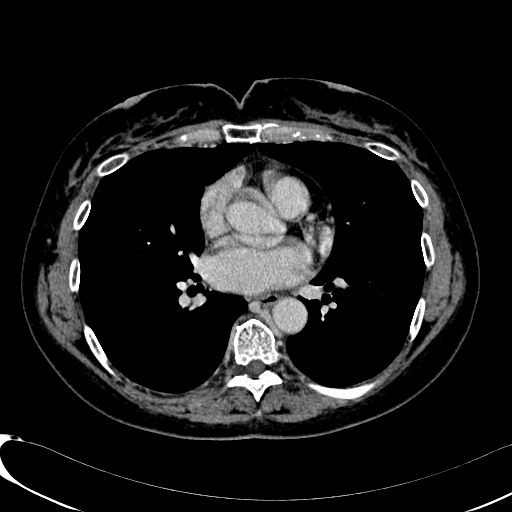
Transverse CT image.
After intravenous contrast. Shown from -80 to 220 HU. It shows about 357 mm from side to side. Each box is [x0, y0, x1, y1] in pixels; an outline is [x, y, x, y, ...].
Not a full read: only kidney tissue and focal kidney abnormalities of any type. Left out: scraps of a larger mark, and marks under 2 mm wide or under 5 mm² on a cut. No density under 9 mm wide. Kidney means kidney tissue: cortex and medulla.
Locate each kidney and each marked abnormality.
The slice lies above the level of the kidneys, by roughly 12 cm; no kidney tissue is cut.